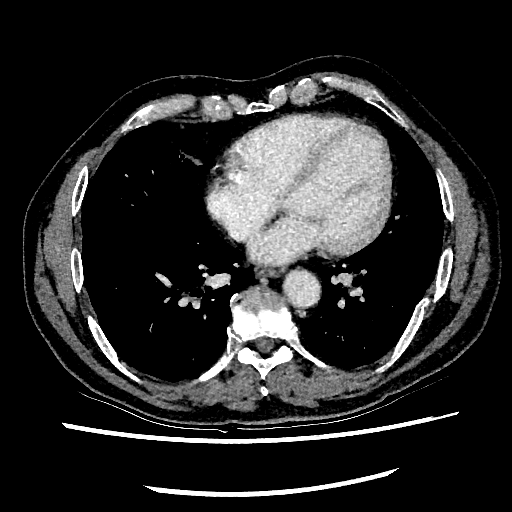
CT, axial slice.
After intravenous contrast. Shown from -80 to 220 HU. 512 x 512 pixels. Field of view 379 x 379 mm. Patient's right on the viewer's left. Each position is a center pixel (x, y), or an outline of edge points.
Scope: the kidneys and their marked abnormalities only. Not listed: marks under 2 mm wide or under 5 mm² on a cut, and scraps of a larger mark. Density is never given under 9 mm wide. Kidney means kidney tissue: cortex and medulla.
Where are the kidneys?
This slice is roughly 11 cm above the level of the kidneys and shows no kidney.
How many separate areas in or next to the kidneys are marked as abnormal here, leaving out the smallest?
None.